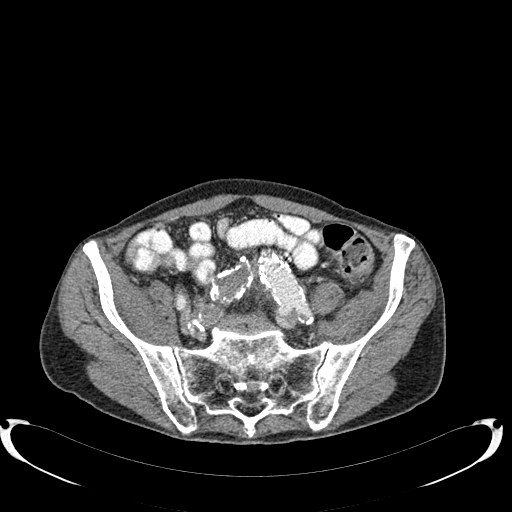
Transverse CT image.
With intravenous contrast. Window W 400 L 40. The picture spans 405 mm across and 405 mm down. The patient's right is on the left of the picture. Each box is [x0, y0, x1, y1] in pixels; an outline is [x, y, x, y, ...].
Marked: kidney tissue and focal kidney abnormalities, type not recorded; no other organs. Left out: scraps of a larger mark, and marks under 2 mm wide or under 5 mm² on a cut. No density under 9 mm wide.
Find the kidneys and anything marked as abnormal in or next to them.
No kidney is on this slice, which lies about 7 cm below the level of the kidney.